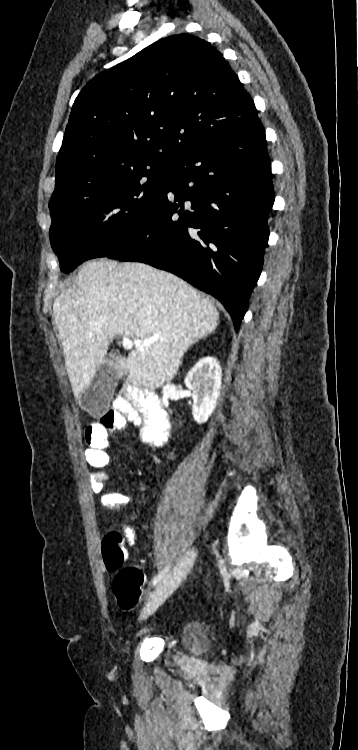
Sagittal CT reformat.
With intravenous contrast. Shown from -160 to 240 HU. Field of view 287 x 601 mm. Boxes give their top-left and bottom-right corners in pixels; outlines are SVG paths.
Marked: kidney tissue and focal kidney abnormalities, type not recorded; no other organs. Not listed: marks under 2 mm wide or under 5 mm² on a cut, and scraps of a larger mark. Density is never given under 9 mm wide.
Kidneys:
The right renal parenchyma is at x1=182 y1=355 x2=224 y2=425.
The right kidney shows no marked focal lesion here.